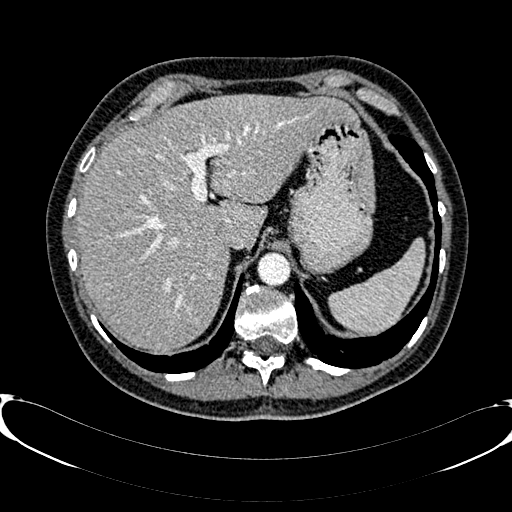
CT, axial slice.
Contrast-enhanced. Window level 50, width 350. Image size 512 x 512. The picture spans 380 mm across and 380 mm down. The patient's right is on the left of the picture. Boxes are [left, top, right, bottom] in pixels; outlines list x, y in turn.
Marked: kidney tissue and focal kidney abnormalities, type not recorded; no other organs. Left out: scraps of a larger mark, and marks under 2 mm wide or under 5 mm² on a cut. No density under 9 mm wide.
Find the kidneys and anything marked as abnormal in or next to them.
The slice lies above the level of the kidneys, by about 3 cm; no kidney tissue is cut.